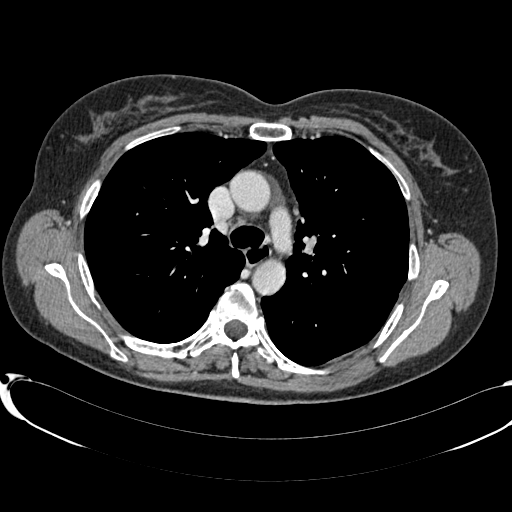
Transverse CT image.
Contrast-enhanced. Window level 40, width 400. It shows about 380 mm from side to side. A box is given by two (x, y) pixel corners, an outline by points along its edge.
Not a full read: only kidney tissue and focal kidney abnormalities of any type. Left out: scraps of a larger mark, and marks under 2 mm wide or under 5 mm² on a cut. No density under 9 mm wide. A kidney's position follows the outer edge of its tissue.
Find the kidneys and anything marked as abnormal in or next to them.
The slice lies above the level of the kidneys, by roughly 20 cm; no kidney tissue is cut.